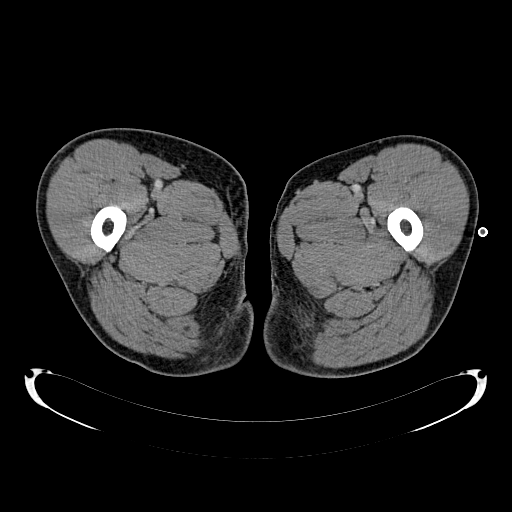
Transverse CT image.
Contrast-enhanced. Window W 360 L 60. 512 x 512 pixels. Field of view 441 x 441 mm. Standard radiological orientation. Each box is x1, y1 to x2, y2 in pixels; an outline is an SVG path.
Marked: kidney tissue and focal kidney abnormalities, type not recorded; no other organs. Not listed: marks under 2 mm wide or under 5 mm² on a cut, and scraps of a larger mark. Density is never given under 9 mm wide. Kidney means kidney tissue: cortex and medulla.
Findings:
The slice lies below the level of the kidneys, by about 25 cm; no kidney tissue is cut.